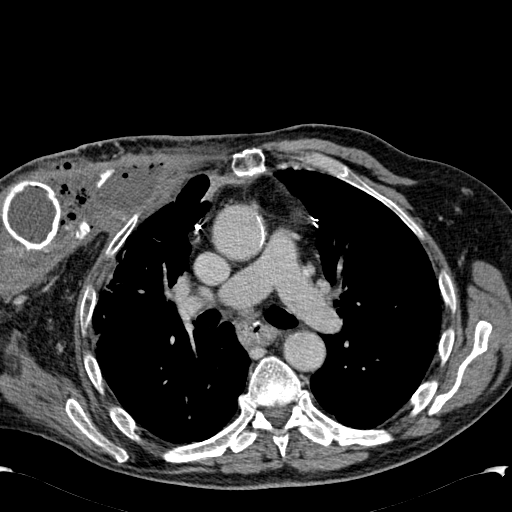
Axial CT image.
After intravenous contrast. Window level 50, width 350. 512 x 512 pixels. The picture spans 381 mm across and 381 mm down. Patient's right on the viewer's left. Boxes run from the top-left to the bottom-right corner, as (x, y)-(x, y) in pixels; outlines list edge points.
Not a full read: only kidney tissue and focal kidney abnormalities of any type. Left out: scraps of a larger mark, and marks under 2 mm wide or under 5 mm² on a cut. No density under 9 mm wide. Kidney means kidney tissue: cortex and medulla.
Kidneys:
No kidney is on this slice, which lies roughly 15 cm above the level of the kidneys.